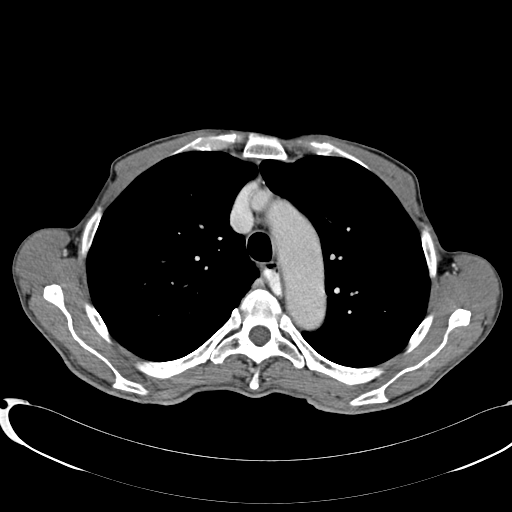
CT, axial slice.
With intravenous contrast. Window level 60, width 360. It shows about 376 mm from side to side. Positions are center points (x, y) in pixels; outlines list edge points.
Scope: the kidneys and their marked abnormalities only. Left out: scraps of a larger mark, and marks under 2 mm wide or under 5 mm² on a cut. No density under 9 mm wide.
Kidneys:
No kidney is on this slice, which lies roughly 18 cm above the level of the kidneys.